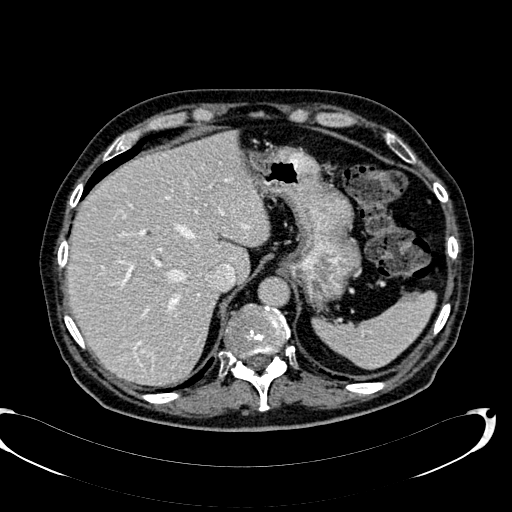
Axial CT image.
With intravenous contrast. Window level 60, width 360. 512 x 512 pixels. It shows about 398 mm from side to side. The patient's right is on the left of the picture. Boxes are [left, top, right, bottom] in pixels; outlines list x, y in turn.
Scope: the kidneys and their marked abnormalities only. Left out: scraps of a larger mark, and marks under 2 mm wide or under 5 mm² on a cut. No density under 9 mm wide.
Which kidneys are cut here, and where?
This slice is roughly 3 cm above the level of the kidneys and shows no kidney.
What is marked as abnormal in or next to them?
None.